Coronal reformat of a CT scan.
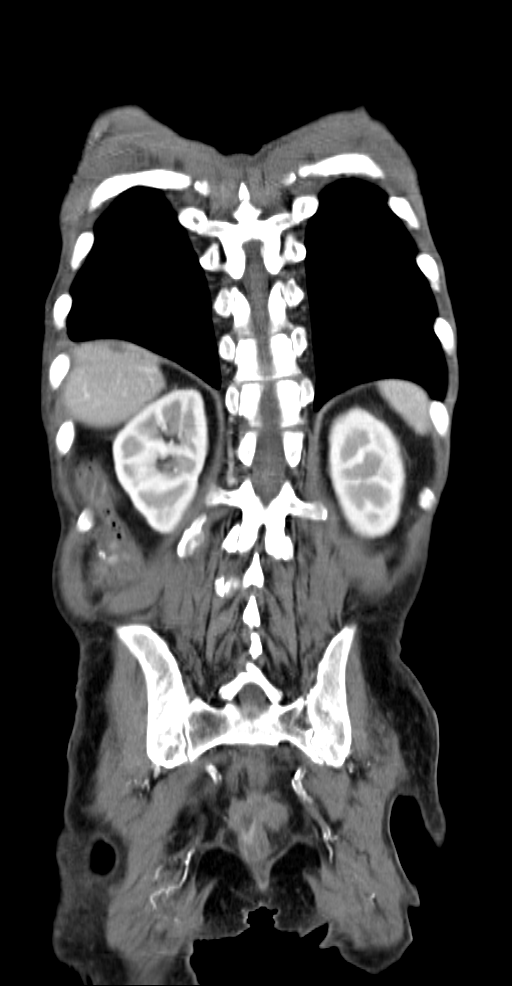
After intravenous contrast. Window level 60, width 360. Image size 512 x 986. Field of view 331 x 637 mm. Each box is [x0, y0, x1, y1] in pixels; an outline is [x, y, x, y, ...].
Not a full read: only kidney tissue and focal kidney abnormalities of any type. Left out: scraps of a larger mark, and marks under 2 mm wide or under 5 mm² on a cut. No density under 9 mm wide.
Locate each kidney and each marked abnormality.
Right kidney tissue: outline [188, 387, 195, 388, 202, 397, 202, 403, 205, 412, 208, 446, 194, 496, 191, 499, 183, 517, 169, 532, 162, 533, 149, 523, 145, 516, 135, 505, 130, 494, 121, 484, 115, 468, 114, 444, 119, 432, 138, 413, 154, 404, 168, 393, 174, 390, 179, 390]. Left kidney tissue: outline [355, 407, 360, 408, 368, 415, 372, 416, 375, 420, 382, 423, 390, 430, 401, 459, 403, 479, 398, 516, 392, 528, 379, 535, 366, 535, 359, 533, 351, 526, 335, 492, 335, 488, 331, 477, 332, 427, 350, 409].
No abnormality is recorded in either kidney on this cut.